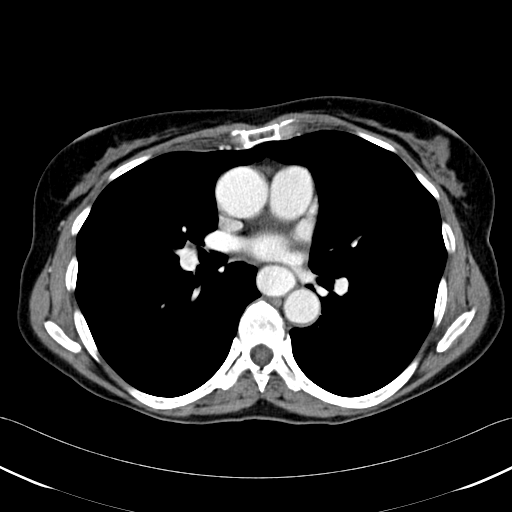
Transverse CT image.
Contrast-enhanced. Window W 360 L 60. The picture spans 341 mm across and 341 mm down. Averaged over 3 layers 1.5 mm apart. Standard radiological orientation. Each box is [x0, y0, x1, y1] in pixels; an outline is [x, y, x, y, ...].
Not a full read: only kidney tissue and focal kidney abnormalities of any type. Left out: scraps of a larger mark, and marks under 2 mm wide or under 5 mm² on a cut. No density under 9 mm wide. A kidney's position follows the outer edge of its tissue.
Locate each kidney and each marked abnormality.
This slice is roughly 10 cm above the level of the kidneys and shows no kidney.